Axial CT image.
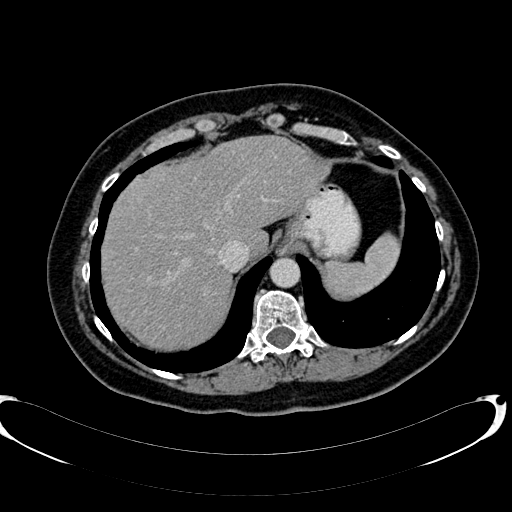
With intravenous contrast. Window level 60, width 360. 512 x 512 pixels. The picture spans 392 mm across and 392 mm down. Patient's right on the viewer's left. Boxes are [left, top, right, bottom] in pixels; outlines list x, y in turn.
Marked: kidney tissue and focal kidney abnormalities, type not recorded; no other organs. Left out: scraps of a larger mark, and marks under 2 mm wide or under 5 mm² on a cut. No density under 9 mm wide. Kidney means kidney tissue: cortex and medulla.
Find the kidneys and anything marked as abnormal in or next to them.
This slice is less than 3 cm above the level of the kidneys and shows no kidney.